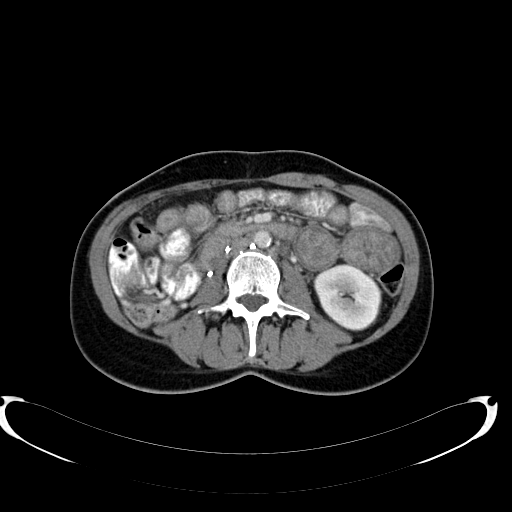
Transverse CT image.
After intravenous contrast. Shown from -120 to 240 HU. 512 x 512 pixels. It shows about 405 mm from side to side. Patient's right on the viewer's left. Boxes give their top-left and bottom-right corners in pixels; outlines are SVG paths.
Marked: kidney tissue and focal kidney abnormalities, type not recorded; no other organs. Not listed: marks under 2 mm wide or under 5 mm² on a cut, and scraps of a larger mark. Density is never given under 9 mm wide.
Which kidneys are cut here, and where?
No right kidney on this image. Left kidney tissue: outline M341 265H347L358 269L370 277L379 287L381 300L378 314L376 318L364 329L352 330L337 323L325 312L317 294L315 288L316 277L321 273Z, cut through its lower pole.
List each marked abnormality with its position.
The left kidney shows no marked focal lesion here.